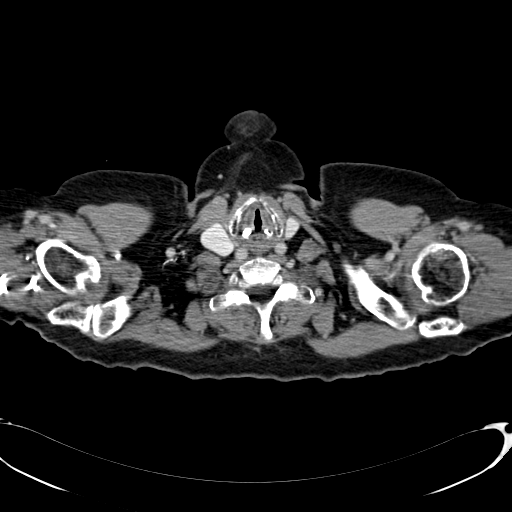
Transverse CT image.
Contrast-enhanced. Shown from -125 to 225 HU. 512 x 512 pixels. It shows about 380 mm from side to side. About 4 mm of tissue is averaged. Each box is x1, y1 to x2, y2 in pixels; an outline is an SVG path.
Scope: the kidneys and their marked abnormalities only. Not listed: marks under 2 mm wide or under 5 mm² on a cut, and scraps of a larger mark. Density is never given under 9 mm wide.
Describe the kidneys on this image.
This slice is roughly 28 cm above the level of the kidneys and shows no kidney.